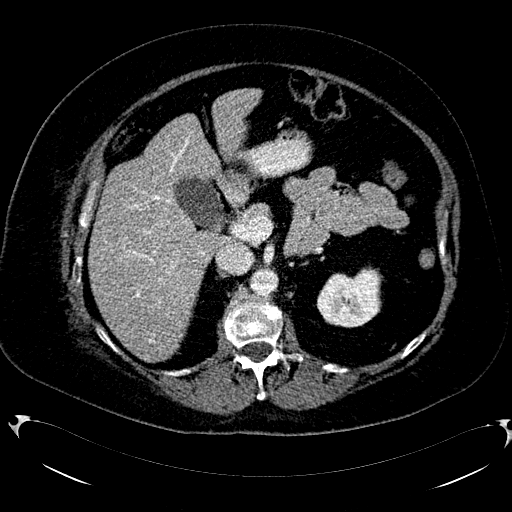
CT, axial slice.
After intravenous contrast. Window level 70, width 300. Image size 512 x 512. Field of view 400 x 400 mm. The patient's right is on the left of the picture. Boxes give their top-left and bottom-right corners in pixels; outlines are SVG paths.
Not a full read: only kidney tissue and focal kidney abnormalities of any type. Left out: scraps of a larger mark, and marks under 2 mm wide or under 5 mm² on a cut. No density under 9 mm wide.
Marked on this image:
The right kidney is not seen on this cut. Left kidney tissue: outline M364 269L375 270L380 276L379 311L372 319L364 325L352 326L351 328H347L346 326L334 325L326 321L318 308H319L317 307V298L319 297L320 292L323 290L325 284L333 275L339 274L346 275L349 278H354Z; the slice crosses its upper pole.
The left kidney shows no marked lesion here.